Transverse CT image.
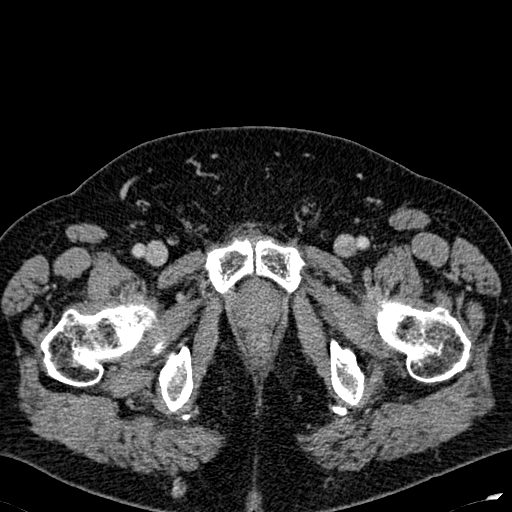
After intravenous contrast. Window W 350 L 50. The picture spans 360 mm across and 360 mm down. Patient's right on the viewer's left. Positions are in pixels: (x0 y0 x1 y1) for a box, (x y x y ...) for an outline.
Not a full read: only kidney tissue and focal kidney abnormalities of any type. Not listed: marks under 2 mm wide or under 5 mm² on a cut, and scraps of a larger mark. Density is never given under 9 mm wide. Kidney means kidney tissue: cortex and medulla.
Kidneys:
The slice lies below the level of the kidneys, by roughly 21 cm; no kidney tissue is cut.